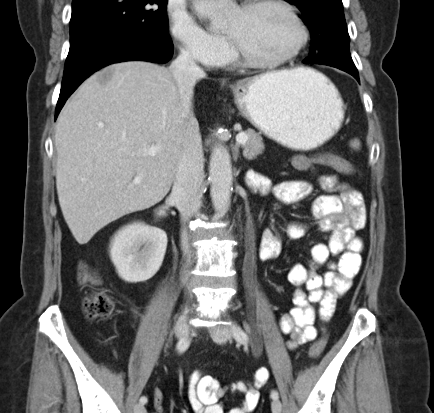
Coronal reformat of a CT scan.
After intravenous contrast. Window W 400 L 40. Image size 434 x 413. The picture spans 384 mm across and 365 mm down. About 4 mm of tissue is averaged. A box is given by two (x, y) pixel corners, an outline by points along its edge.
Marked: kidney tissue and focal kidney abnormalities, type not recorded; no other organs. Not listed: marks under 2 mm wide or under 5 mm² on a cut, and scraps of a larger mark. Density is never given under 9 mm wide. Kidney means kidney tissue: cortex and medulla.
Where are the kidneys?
Right kidney (108, 220)-(170, 285). The left kidney is not seen on this cut.
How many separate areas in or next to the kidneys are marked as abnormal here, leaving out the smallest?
None.
The right kidney shows no marked focal abnormality here.